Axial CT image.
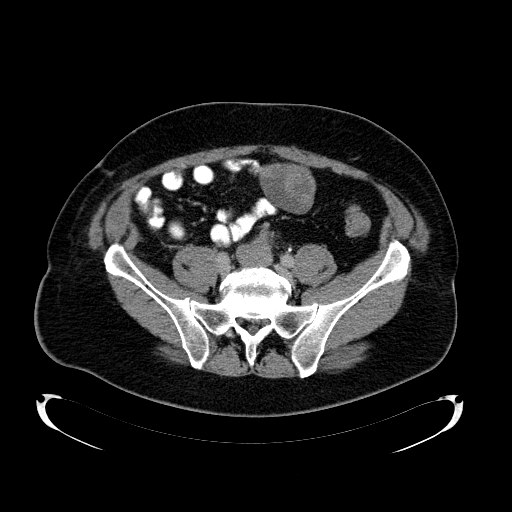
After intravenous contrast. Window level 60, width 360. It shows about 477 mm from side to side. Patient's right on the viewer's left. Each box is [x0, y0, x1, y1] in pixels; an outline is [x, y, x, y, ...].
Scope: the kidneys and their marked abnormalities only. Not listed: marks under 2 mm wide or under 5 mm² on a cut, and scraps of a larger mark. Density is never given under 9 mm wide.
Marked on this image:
No kidney is on this slice, which lies roughly 9 cm below the level of the kidneys.